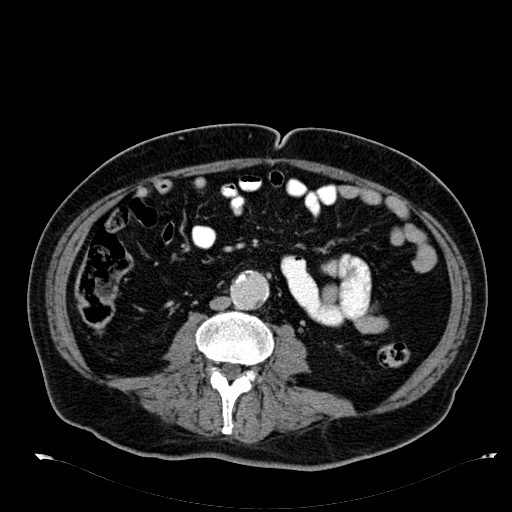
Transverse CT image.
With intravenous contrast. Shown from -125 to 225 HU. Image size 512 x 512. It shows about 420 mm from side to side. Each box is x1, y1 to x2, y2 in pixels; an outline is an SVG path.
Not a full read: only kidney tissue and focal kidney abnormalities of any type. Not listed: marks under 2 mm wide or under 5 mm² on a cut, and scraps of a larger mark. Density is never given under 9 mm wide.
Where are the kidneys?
This slice is less than 3 cm below the level of the kidneys and shows no kidney.
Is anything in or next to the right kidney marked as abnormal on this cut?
No.
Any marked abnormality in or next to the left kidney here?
No.